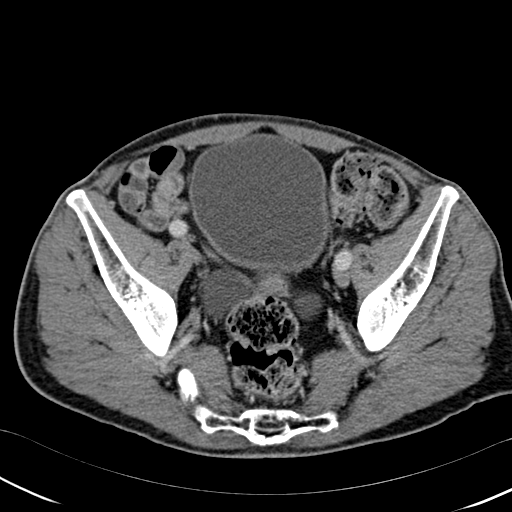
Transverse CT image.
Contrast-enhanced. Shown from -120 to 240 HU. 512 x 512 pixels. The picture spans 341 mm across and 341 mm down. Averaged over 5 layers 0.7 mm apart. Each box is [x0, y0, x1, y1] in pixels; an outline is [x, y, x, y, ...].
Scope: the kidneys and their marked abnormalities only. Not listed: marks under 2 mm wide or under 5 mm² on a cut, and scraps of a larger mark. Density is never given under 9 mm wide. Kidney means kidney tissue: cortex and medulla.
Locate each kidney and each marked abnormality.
No kidney is on this slice, which lies roughly 12 cm below the level of the kidneys.